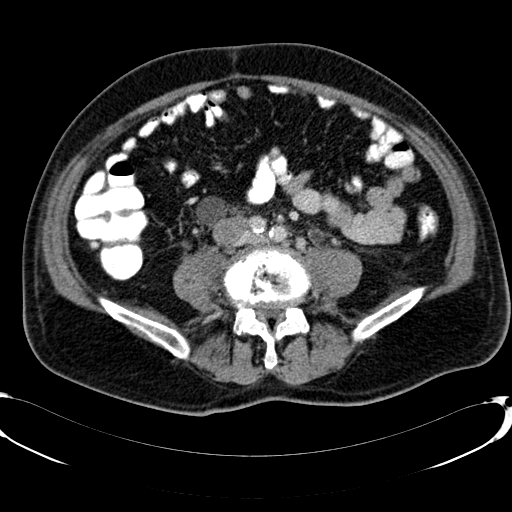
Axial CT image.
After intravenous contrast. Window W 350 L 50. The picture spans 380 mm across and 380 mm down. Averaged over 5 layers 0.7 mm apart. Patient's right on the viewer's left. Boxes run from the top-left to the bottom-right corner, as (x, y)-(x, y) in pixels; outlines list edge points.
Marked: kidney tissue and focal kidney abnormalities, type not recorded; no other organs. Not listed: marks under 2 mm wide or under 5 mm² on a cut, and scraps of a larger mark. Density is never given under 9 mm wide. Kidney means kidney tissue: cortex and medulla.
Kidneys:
No kidney is on this slice, which lies about 3 cm below the level of the kidneys.